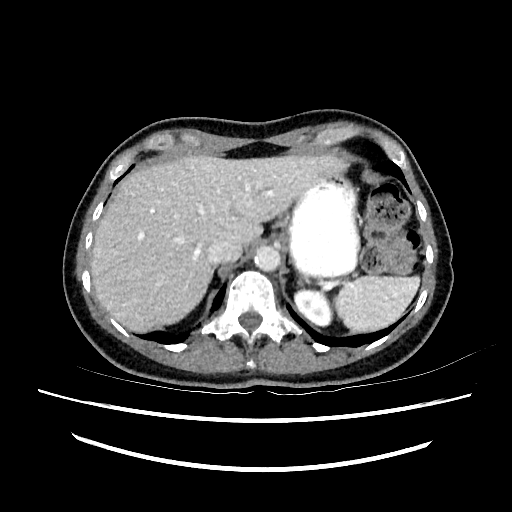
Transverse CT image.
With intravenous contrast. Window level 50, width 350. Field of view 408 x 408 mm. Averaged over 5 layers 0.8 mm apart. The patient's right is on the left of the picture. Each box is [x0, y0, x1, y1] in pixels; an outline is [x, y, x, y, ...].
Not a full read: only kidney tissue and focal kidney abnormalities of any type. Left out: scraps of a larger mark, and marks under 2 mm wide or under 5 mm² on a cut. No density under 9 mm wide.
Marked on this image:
This cut lies at the very end of the right kidney. Left kidney tissue: outline [301, 291, 318, 291, 324, 296, 333, 311, 333, 318, 329, 325, 326, 326, 318, 325, 309, 320, 302, 313, 295, 303, 295, 298, 297, 294], cut through its upper pole.
No lesion is recorded in the left kidney on this cut.